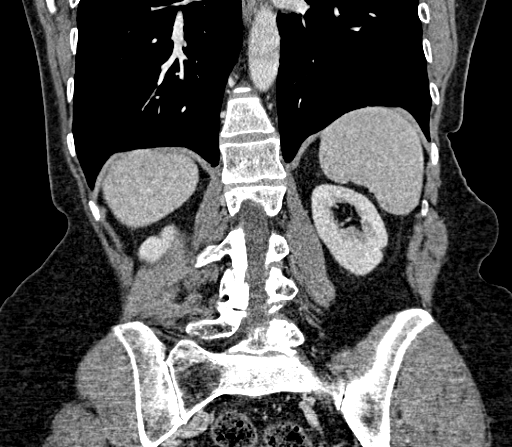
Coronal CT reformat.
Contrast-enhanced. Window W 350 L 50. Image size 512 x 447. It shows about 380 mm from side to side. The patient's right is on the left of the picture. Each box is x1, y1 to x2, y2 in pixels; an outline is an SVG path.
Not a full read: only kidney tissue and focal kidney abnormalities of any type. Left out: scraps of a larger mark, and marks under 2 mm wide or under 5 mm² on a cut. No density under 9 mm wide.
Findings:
Right kidney x1=137 y1=225 x2=179 y2=262. The left renal parenchyma is at x1=309 y1=182 x2=390 y2=276.
No focal abnormality is recorded in either kidney on this cut.